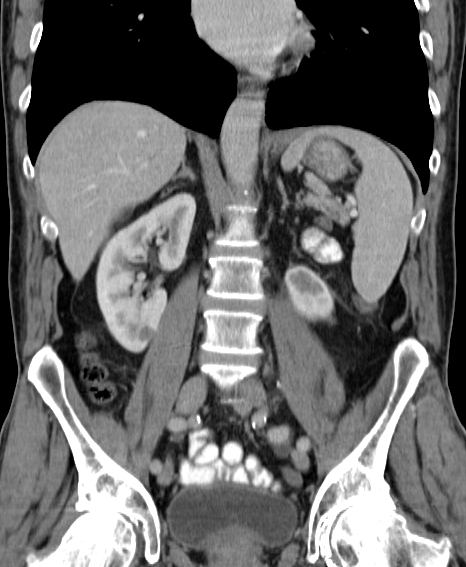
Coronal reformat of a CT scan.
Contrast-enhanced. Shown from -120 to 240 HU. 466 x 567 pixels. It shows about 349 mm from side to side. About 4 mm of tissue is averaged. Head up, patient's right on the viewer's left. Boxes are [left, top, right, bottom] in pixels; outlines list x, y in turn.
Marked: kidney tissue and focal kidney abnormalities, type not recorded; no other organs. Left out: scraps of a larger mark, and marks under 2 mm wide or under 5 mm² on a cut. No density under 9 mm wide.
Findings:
Right kidney tissue: outline [177, 194, 189, 194, 192, 196, 195, 202, 194, 222, 191, 229, 189, 243, 187, 245, 186, 257, 181, 266, 176, 271, 164, 270, 159, 261, 160, 248, 156, 239, 155, 238, 148, 244, 146, 257, 142, 258, 140, 262, 134, 266, 134, 278, 131, 286, 131, 293, 133, 294, 135, 291, 138, 292, 139, 303, 141, 305, 148, 297, 155, 287, 159, 287, 166, 292, 166, 305, 160, 319, 158, 329, 154, 332, 150, 326, 146, 325, 141, 331, 140, 337, 144, 340, 148, 340, 147, 346, 143, 351, 139, 353, 133, 353, 128, 351, 125, 347, 123, 347, 118, 342, 118, 340, 112, 335, 107, 327, 106, 321, 100, 308, 97, 295, 97, 270, 100, 258, 107, 243, 114, 235, 122, 230, 123, 227, 129, 226, 143, 215, 147, 214, 155, 206]. Left kidney tissue: outline [299, 263, 315, 271, 326, 283, 333, 300, 332, 309, 326, 317, 307, 317, 303, 315, 293, 303, 286, 287, 285, 274, 290, 264].
Right renal focal lesion, at [112, 210, 122, 219]; only its edge is cut here.
Focal lesion of the right kidney, medial lower third, 12 x 10 mm, at [139, 324, 155, 342]; attenuation near 55 HU, hypodense to the adjacent parenchyma (130 HU).
No focal lesion is recorded in the left kidney on this cut.